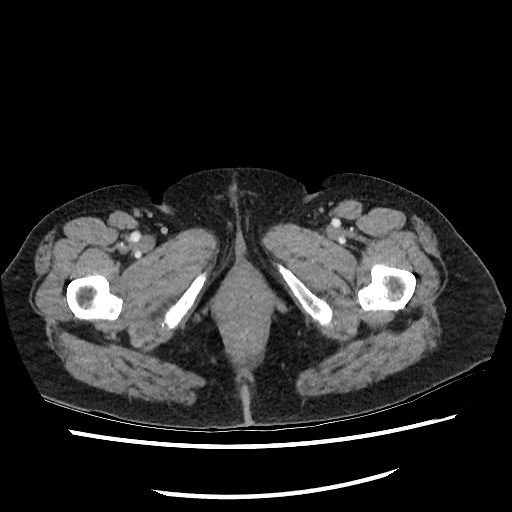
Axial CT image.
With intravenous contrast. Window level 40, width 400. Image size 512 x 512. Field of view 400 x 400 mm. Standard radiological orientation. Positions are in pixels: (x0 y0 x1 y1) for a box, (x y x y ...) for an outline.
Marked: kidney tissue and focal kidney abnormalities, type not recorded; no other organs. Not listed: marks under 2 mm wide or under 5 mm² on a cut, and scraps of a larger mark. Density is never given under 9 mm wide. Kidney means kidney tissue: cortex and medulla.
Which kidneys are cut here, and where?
The slice lies below the level of the kidneys, by about 19 cm; no kidney tissue is cut.
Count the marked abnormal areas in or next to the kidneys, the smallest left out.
None.